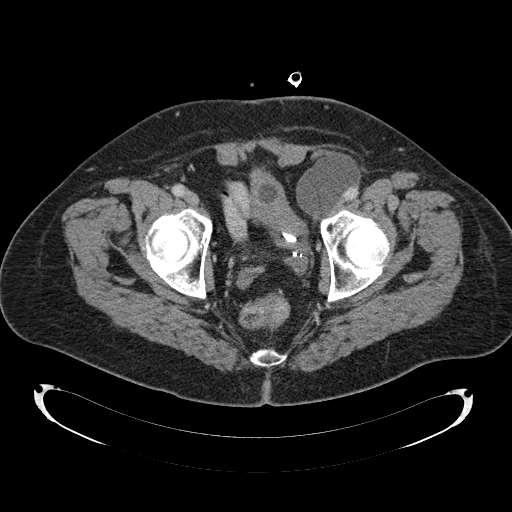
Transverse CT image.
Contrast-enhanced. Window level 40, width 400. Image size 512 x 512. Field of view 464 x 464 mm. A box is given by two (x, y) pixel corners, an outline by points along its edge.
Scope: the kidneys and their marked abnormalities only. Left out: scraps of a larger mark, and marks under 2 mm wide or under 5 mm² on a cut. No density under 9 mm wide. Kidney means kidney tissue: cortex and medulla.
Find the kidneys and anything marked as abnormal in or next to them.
No kidney is on this slice, which lies about 17 cm below the level of the kidneys.